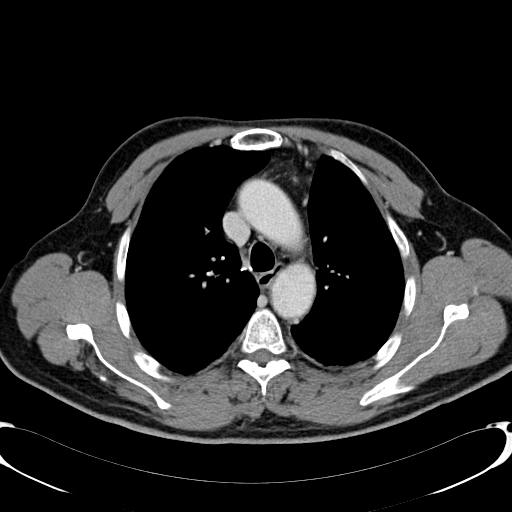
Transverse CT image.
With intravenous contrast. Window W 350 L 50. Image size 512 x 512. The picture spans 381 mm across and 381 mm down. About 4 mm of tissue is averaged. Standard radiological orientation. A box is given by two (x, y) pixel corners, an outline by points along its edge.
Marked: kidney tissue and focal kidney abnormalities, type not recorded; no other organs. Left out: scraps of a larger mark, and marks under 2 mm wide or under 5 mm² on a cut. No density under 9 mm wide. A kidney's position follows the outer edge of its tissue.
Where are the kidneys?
The slice lies above the level of the kidneys, by roughly 21 cm; no kidney tissue is cut.
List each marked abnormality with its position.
None.